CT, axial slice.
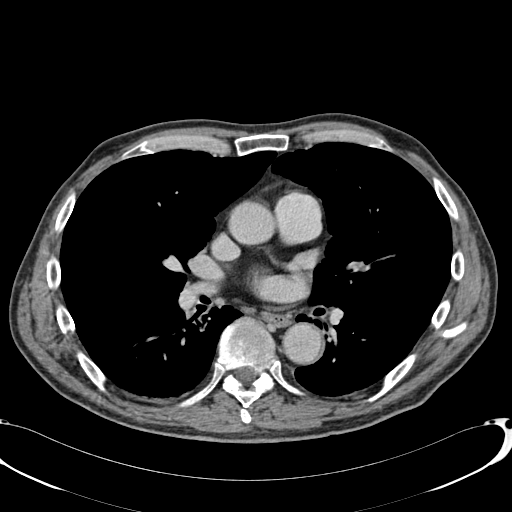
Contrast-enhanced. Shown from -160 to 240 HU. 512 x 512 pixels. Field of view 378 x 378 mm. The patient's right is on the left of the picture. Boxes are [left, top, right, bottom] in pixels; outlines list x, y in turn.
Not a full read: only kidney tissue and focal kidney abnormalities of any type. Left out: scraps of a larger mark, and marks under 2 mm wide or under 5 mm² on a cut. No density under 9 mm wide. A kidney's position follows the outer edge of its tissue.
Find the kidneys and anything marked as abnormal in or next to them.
No kidney is on this slice, which lies about 15 cm above the level of the kidneys.